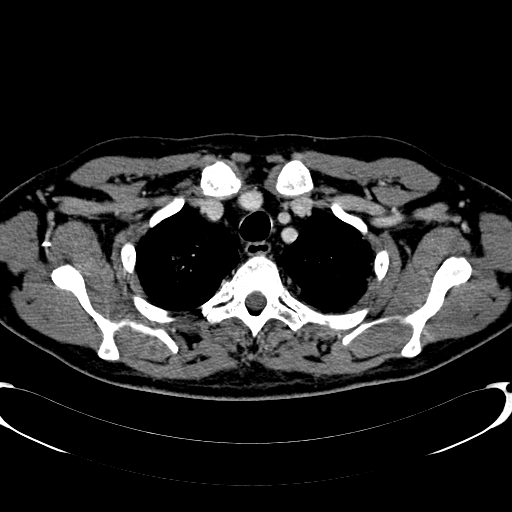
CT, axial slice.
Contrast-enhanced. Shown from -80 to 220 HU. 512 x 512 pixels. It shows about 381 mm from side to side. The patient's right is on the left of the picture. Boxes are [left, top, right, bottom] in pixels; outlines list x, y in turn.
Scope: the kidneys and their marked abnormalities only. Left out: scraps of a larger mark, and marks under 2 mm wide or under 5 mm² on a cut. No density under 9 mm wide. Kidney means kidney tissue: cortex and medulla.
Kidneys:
This slice is roughly 21 cm above the level of the kidneys and shows no kidney.